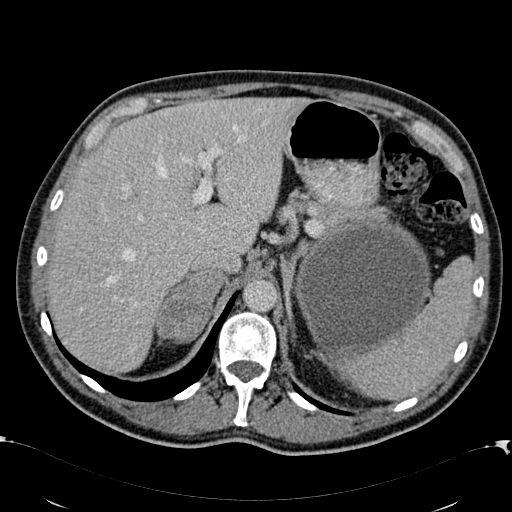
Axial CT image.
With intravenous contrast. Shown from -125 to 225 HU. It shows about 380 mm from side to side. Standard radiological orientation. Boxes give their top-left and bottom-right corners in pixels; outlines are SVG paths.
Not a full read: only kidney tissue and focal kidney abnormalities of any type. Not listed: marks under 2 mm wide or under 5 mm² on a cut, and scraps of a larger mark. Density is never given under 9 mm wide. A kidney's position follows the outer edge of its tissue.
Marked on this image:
No right kidney on this image. No left kidney tissue is outlined on this cut, only the focal abnormality.
Focal abnormality of the left kidney, 104 by 92 mm, outline M361 218H371L399 227L405 231L421 247L428 261L427 292L417 314L407 323L404 329L398 334L388 339L359 347L339 348L324 346L318 342L300 305L298 297L299 276L311 248L323 232L339 223Z; mean about 15 HU.